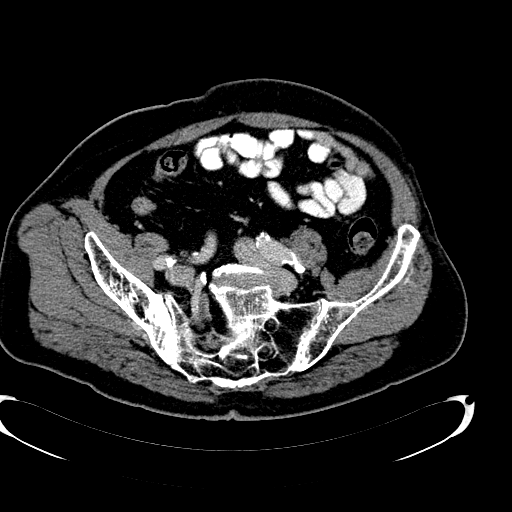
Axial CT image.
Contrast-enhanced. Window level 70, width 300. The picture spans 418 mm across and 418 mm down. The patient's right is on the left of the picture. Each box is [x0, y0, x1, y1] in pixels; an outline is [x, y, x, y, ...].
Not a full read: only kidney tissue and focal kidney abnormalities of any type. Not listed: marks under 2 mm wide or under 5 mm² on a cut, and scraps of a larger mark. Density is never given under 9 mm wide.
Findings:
The slice lies below the level of the kidneys, by roughly 8 cm; no kidney tissue is cut.